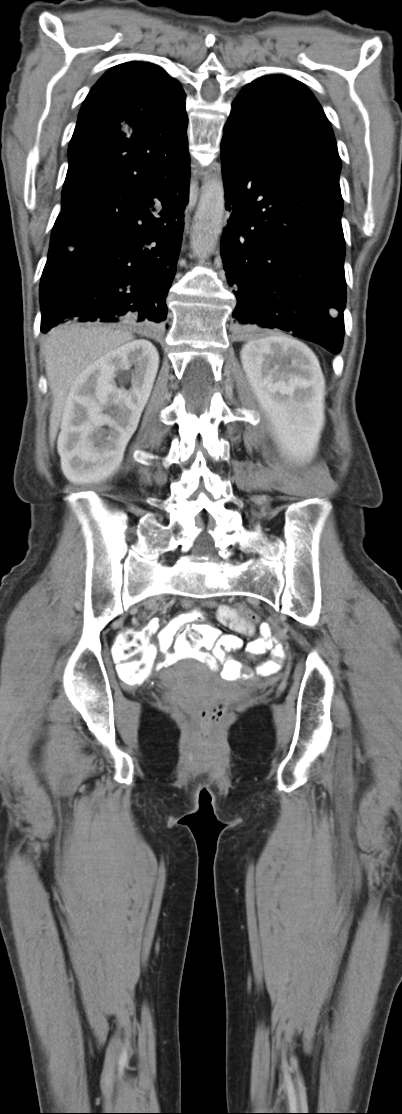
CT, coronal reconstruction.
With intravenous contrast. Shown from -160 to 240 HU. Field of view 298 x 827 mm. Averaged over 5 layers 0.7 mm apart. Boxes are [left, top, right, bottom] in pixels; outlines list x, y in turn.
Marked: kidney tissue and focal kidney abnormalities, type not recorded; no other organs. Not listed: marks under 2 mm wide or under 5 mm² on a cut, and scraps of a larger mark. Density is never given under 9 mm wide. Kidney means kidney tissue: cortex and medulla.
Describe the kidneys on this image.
Right kidney tissue: [55, 336, 161, 487]. The left renal parenchyma is at [239, 334, 328, 464].
Right renal focal lesion, at [79, 392, 99, 399]; seen only at its margin on this cut.
No focal lesion is recorded in the left kidney on this cut.